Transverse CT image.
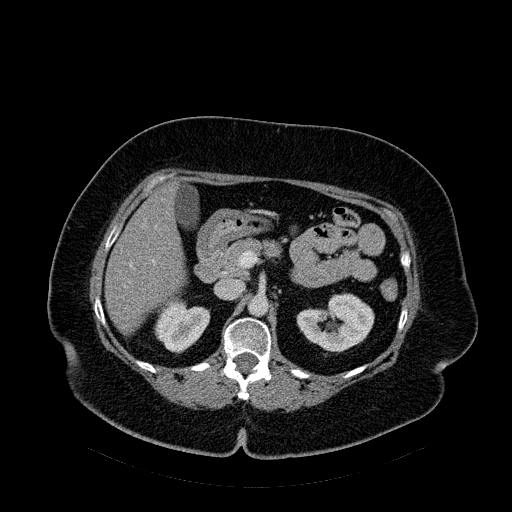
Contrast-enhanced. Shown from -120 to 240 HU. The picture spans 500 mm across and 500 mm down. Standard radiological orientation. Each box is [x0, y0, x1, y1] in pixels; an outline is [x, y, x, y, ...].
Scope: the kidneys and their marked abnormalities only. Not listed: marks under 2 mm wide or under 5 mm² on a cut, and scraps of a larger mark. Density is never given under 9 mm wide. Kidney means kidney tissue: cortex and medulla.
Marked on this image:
Right kidney tissue: [156, 303, 212, 353], cut through its upper pole. The left renal parenchyma is at [296, 293, 376, 353].
No focal abnormality is marked in either kidney on this image.